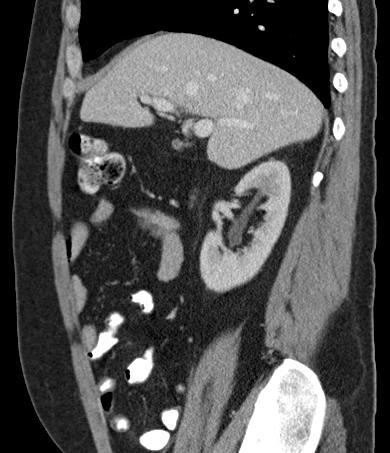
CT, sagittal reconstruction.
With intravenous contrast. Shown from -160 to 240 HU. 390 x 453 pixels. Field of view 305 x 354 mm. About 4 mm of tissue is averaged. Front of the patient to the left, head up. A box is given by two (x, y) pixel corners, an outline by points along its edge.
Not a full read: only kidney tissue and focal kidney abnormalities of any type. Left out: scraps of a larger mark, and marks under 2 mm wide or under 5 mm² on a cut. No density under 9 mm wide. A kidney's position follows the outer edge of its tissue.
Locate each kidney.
The right renal parenchyma is at (198, 158)-(293, 294).
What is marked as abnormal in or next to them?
The right kidney shows no marked lesion here.